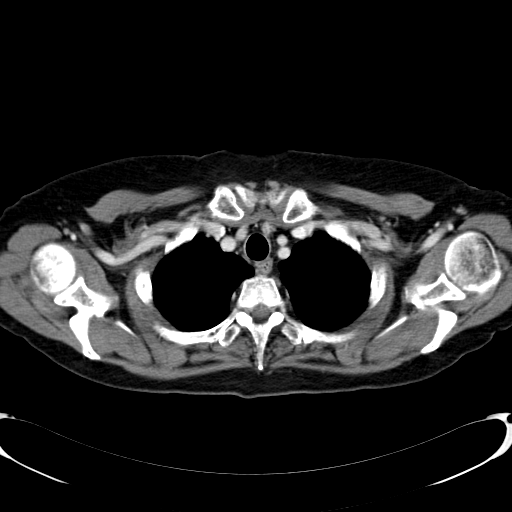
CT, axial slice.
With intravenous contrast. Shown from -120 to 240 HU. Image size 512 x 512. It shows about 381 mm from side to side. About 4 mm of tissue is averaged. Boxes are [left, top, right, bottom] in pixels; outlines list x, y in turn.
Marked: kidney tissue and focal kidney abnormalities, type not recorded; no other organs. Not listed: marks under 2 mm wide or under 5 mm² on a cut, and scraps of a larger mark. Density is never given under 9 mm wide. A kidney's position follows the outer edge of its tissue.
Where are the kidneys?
This slice is roughly 24 cm above the level of the kidney and shows no kidney.
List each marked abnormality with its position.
None.